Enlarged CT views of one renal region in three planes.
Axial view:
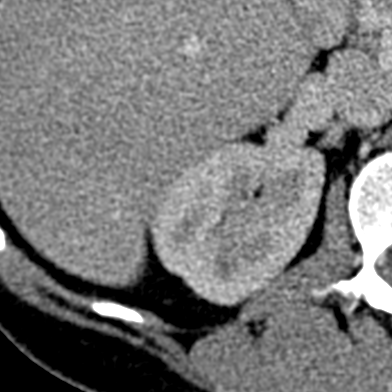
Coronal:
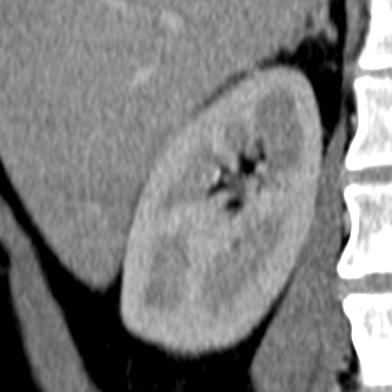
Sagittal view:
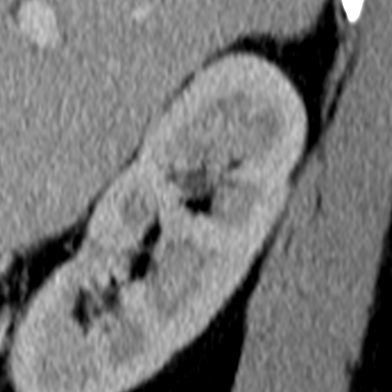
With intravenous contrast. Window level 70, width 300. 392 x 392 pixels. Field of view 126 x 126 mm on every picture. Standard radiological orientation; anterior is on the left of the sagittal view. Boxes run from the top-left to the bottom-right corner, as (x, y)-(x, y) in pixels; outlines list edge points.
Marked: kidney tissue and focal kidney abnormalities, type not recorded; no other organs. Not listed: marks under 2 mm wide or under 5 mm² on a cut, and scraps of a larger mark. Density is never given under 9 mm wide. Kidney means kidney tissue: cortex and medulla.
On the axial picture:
Right kidney (148, 137)-(328, 310).
No focal abnormality is recorded in the right kidney on this cut.
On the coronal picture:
Right kidney tissue: (117, 62)-(328, 359).
The right kidney shows no marked focal abnormality here.
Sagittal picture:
Right kidney tissue: (8, 48)-(311, 391).
The right kidney shows no marked focal abnormality here.